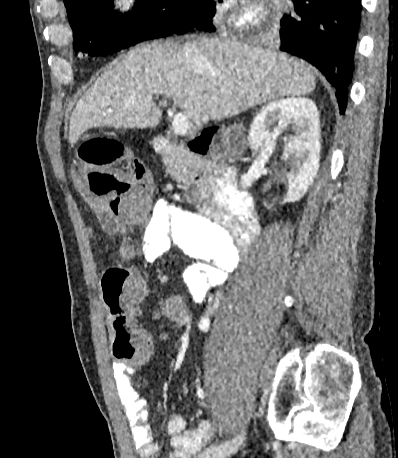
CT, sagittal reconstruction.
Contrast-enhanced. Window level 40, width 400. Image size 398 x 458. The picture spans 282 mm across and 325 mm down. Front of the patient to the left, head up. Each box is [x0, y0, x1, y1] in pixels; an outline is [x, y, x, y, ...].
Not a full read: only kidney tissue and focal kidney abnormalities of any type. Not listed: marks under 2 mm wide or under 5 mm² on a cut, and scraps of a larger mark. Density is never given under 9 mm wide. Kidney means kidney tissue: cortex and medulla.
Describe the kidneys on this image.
Right kidney [247, 94, 322, 201].
The right kidney shows no marked focal abnormality here.